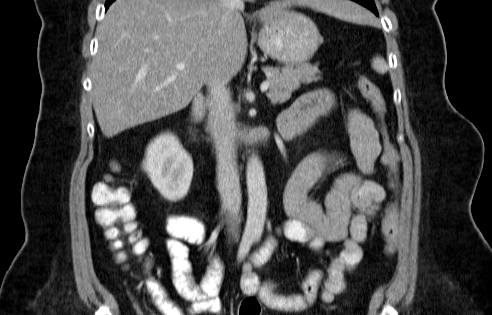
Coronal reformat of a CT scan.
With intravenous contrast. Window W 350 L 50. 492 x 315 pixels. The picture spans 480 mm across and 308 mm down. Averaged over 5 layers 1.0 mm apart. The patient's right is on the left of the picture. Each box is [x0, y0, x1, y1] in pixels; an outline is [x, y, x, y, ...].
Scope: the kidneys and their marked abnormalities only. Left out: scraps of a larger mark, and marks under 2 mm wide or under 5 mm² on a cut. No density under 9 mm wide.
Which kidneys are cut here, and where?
Right kidney tissue: [144, 132, 195, 202]. The left kidney is not seen on this cut.
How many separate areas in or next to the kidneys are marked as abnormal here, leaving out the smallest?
None.
No lesion is recorded in the right kidney on this cut.